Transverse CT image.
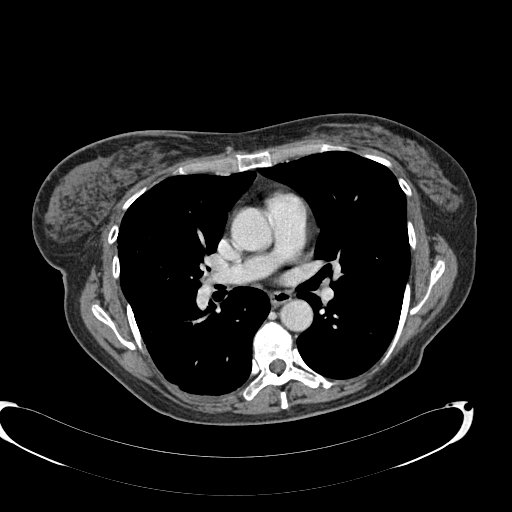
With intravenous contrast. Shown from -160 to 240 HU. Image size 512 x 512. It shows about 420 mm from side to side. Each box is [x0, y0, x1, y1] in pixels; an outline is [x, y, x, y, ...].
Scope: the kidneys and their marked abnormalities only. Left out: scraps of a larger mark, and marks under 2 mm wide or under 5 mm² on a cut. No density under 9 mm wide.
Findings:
The slice lies above the level of the kidneys, by roughly 13 cm; no kidney tissue is cut.